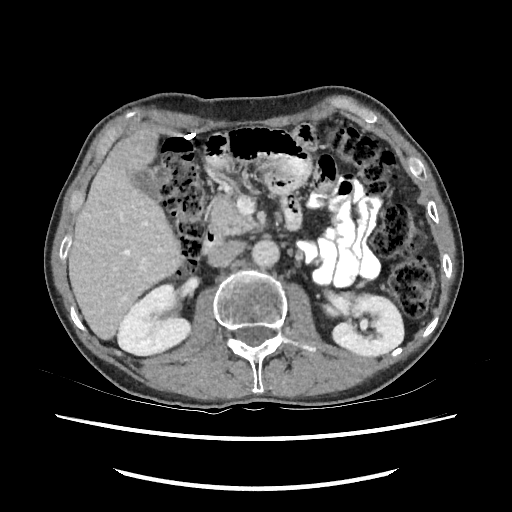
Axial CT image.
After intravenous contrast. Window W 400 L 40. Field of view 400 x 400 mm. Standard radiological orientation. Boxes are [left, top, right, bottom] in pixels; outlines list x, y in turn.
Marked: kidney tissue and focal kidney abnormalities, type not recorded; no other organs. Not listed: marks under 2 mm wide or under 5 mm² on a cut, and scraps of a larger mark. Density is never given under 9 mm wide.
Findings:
Right kidney [116, 283, 192, 358], cut through its mid portion. Left kidney tissue: [330, 294, 406, 357], at the level of its mid portion.
No focal abnormality is recorded in either kidney on this cut.